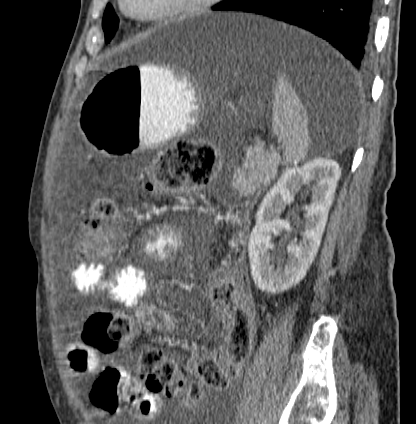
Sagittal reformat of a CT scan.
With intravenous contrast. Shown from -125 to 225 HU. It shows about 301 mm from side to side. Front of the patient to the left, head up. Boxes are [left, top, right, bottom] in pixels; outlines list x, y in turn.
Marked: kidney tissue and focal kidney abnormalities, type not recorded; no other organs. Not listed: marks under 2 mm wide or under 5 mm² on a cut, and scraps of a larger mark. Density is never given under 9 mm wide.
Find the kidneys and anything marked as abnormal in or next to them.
Left kidney tissue: outline [315, 159, 331, 159, 341, 168, 341, 175, 336, 183, 335, 197, 330, 208, 322, 240, 318, 247, 313, 263, 301, 282, 286, 292, 280, 292, 278, 294, 268, 295, 255, 284, 250, 267, 249, 238, 255, 225, 259, 209, 262, 204, 262, 201, 288, 168, 291, 168, 306, 161, 313, 161].
No focal lesion is recorded in the left kidney on this cut.